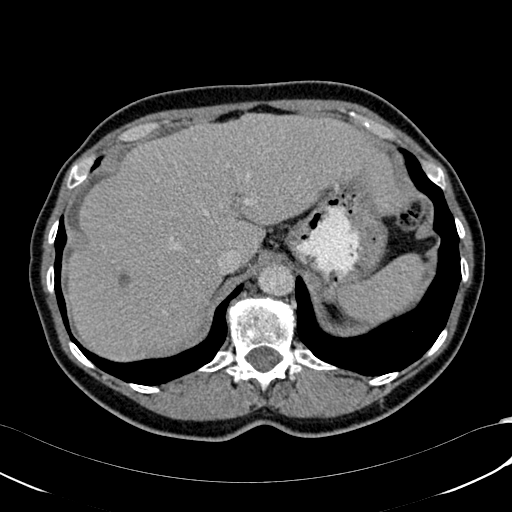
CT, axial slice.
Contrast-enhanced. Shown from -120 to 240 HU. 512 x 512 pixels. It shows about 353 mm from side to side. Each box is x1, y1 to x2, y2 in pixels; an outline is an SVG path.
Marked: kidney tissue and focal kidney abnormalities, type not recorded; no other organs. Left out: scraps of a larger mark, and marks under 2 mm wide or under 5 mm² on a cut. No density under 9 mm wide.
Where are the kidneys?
This slice is less than 3 cm above the level of the kidneys and shows no kidney.
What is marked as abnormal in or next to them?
None.